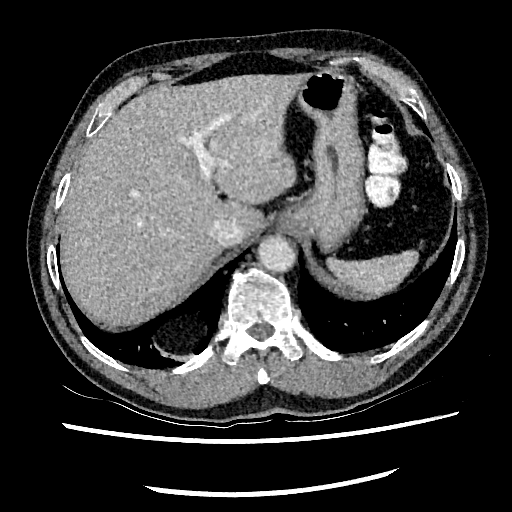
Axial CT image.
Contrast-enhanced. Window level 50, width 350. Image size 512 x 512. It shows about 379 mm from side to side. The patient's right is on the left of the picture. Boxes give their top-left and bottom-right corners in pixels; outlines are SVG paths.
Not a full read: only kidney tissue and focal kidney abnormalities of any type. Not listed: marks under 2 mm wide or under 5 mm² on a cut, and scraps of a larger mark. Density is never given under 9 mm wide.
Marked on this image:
This slice is roughly 4 cm above the level of the kidneys and shows no kidney.